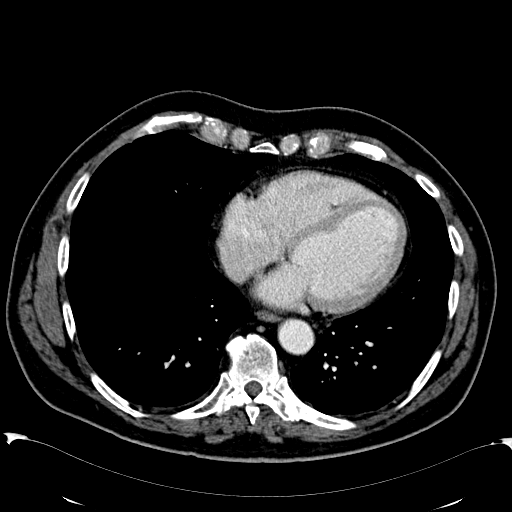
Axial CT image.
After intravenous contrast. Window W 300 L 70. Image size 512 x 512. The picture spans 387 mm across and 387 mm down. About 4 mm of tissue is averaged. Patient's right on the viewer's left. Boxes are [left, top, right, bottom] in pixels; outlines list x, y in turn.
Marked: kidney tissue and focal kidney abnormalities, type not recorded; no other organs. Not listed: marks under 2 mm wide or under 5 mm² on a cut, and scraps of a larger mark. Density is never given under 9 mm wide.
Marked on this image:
This slice is about 7 cm above the level of the kidneys and shows no kidney.